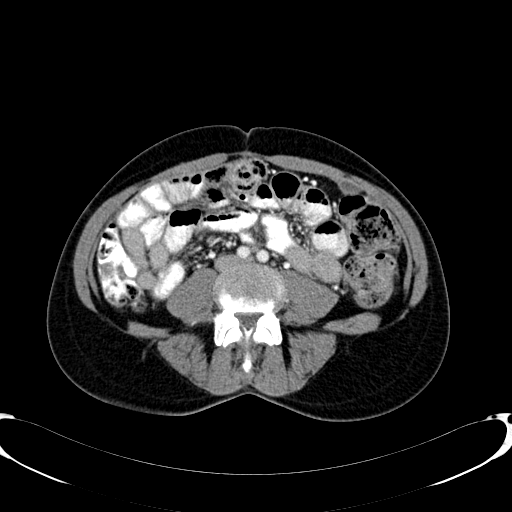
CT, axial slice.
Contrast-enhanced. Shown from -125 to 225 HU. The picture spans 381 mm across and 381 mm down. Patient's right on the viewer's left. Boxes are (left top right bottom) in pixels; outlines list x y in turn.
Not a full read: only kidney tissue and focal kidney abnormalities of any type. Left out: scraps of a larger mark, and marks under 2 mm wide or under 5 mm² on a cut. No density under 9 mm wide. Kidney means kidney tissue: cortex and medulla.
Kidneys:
No kidney is on this slice, which lies about 3 cm below the level of the kidneys.